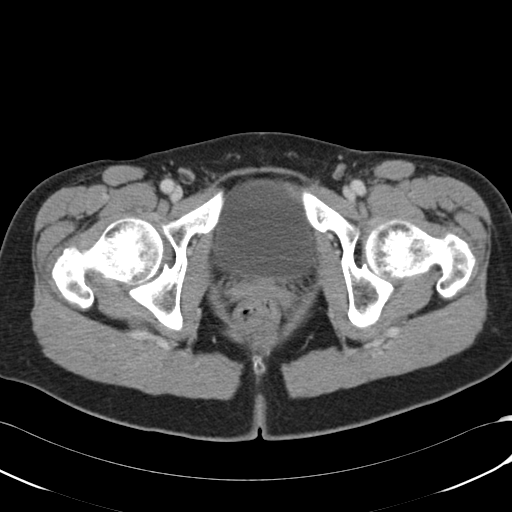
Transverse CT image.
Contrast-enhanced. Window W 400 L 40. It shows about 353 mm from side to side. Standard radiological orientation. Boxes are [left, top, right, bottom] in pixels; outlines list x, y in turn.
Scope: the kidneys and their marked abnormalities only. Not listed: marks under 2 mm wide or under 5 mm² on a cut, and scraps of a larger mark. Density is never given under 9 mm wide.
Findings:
The slice lies below the level of the kidneys, by about 18 cm; no kidney tissue is cut.